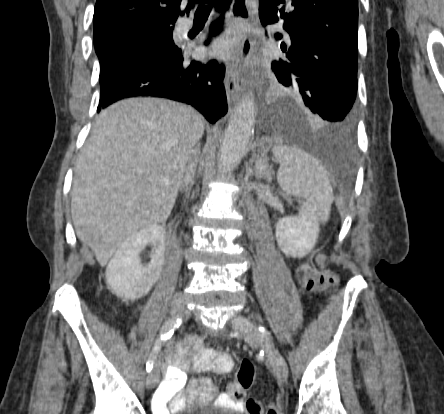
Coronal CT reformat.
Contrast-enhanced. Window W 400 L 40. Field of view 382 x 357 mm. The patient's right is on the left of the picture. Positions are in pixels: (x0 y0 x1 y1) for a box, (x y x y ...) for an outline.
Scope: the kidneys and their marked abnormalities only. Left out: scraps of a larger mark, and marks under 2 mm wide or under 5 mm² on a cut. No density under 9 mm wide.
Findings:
Right kidney (103 223 169 303). Left kidney (273 202 322 260).
No focal abnormality is recorded in either kidney on this cut.